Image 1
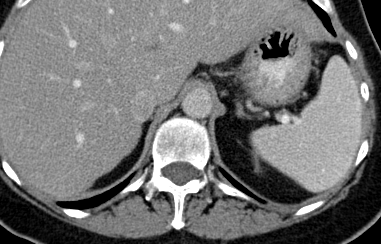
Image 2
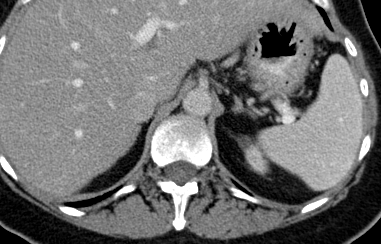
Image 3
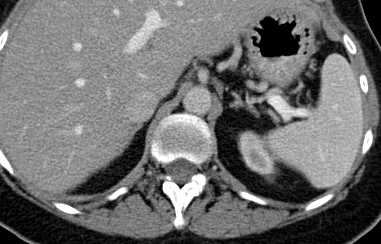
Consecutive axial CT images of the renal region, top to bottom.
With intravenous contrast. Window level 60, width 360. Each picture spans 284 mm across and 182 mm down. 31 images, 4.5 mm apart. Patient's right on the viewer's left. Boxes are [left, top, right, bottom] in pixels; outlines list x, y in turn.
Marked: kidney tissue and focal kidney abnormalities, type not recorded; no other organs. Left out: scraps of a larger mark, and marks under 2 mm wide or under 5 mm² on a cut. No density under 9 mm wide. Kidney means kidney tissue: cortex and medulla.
The left kidney comes into view on image 2. No abnormality is marked on images 1 to 3.
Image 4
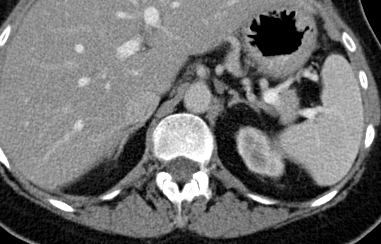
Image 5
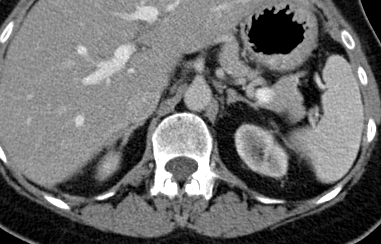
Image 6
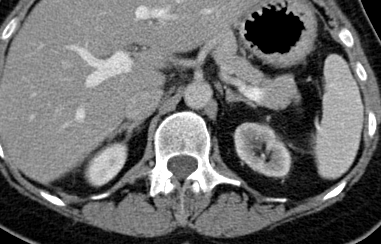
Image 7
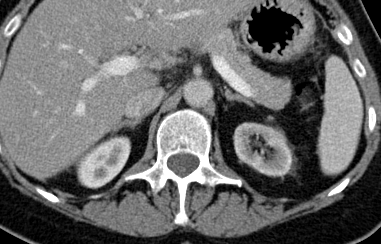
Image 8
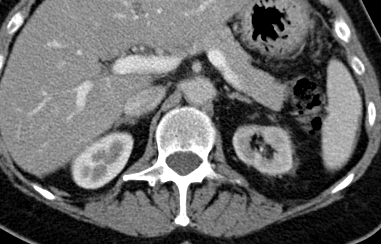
Right kidney: first seen on image 5. On image 4, left kidney [233, 125, 286, 179]. Images 4 to 8: no abnormality recorded.
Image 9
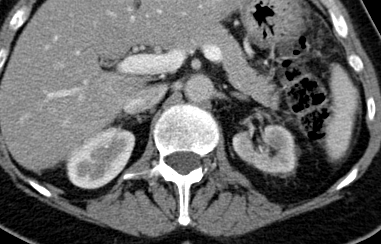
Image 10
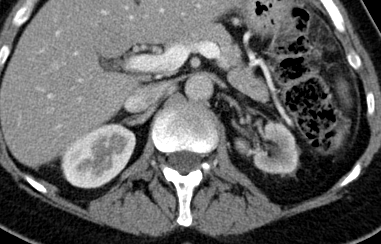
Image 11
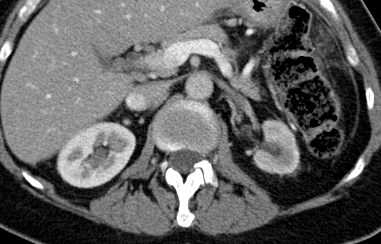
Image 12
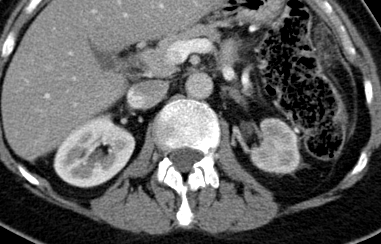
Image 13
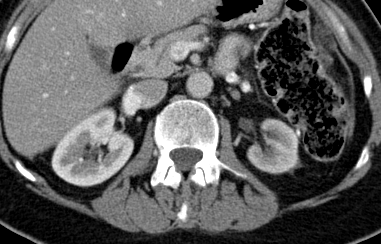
Image 12: right kidney [52, 112, 137, 190] and left kidney [248, 116, 302, 176]. Images 9 to 13: no abnormality recorded.
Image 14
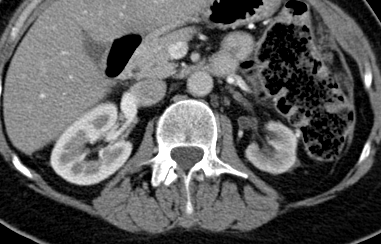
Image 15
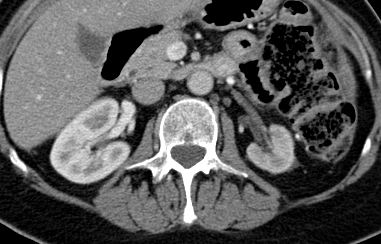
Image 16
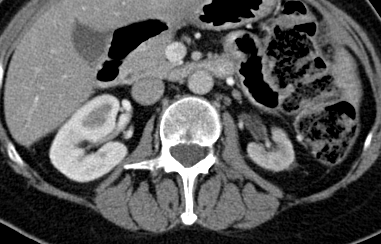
Image 14: right kidney [48, 100, 134, 187] and left kidney [244, 119, 299, 176]. No abnormality is marked on images 14 to 16.
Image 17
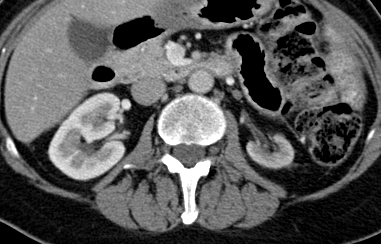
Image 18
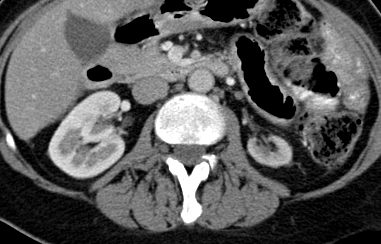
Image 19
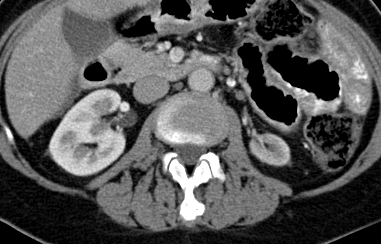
Image 18: right kidney [46, 89, 126, 179] and left kidney [245, 133, 294, 168]. Images 17 to 19: no abnormality recorded.
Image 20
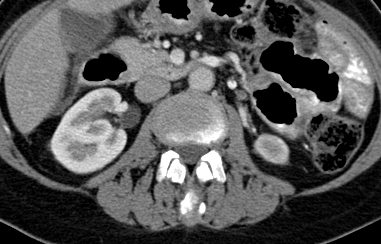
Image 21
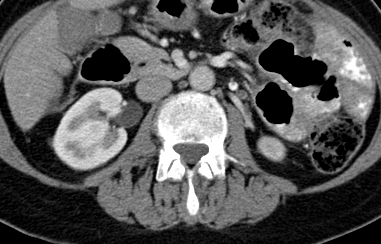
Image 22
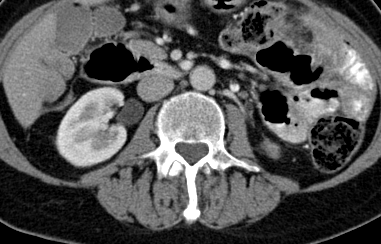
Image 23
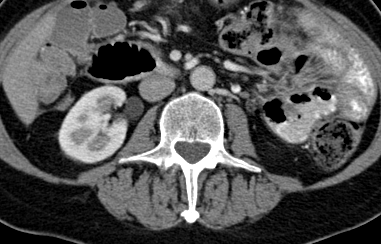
Image 20: right kidney [48, 86, 129, 175] and left kidney [252, 132, 291, 166]. No abnormality is marked on images 20 to 23. Left kidney: last seen on image 22.
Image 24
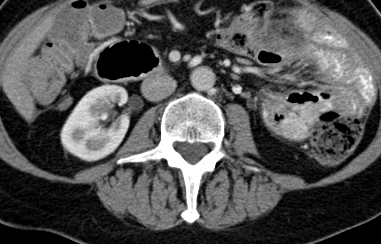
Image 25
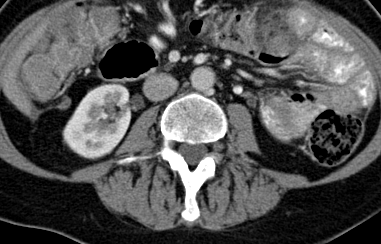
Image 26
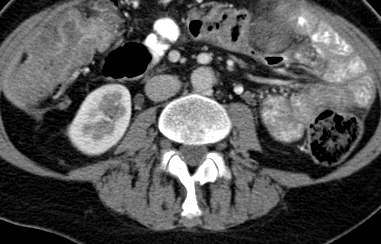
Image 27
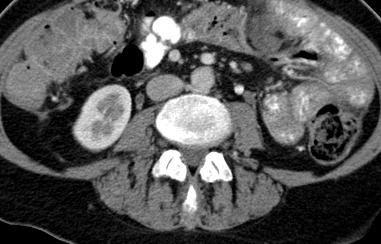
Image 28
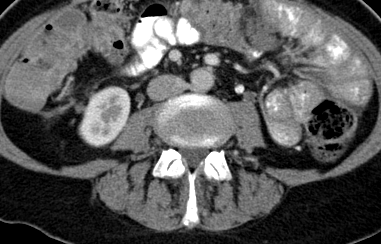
On image 24, right kidney [60, 83, 131, 163]. No abnormality is marked on images 24 to 28.
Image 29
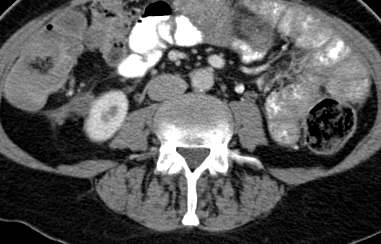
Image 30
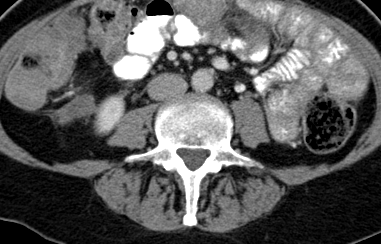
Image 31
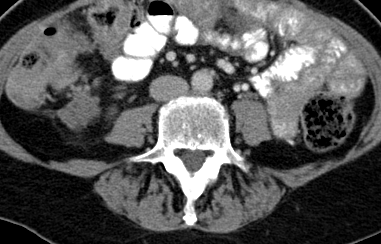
Image 29: right kidney [83, 88, 130, 144]. No abnormality is marked on images 29 to 31. Right kidney: last seen on image 30.
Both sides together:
Right kidney: about 13 cm long, about 200 mL of kidney tissue, no marked abnormalities.
Left kidney: about 9.5 cm long, about 70 mL of kidney tissue, no marked abnormalities.